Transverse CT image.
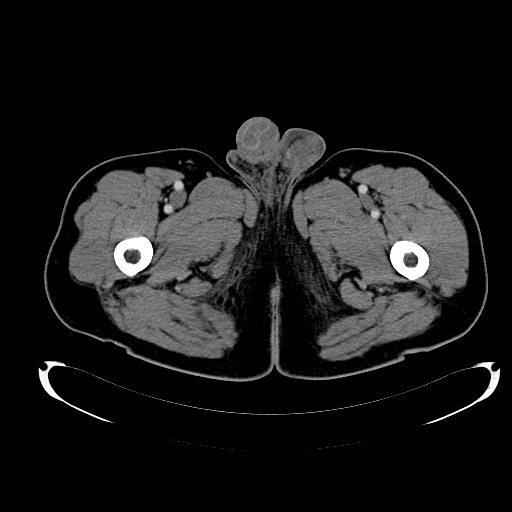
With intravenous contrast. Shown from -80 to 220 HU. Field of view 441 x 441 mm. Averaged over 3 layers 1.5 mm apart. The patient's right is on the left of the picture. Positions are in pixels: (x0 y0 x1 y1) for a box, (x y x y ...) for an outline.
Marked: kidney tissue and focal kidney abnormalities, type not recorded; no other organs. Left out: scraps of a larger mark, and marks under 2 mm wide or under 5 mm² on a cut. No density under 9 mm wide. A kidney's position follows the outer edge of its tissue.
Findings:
The slice lies below the level of the kidneys, by roughly 25 cm; no kidney tissue is cut.